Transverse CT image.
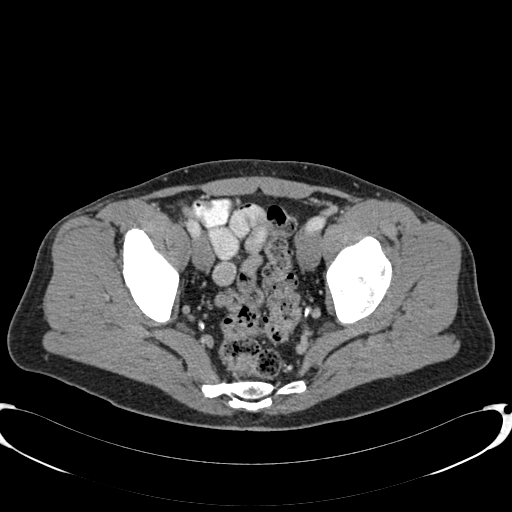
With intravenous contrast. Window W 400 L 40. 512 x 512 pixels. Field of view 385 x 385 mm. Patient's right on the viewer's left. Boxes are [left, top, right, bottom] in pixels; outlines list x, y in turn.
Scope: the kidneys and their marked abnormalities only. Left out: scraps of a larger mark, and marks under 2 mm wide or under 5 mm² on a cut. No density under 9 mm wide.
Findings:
This slice is roughly 12 cm below the level of the kidneys and shows no kidney.